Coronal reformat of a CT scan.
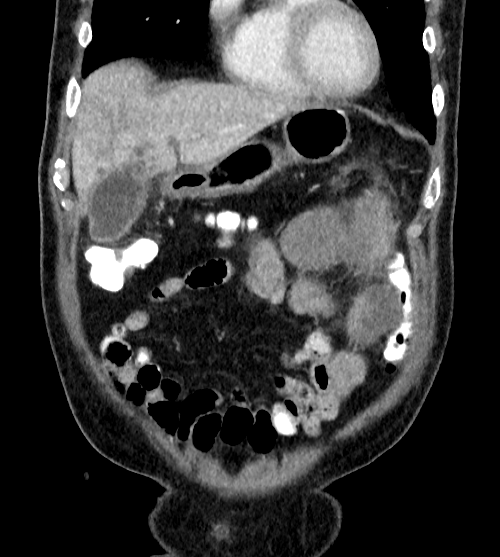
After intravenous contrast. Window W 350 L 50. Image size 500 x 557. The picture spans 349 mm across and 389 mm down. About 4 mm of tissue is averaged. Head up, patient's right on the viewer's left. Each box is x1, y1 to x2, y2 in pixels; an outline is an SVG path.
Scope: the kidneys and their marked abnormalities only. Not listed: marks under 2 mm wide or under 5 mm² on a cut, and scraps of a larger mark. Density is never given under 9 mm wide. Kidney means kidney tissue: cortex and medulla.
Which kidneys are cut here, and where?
The right kidney is not seen on this cut. No left kidney tissue is outlined on this cut, only the focal lesion.
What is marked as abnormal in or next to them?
- 81 mm focal lesion of the left kidney, outline M372 190L377 191L387 202L389 208L390 221L392 224V235L394 241V252L392 259L388 265L383 266L381 270L376 274H371L366 270L358 269L361 267L351 264H343L330 269L305 271L298 269L285 259V254L280 237L284 230L294 220L318 207L339 206L354 202L362 198Z; mean about 55 HU.
- Focal lesion of the left kidney, 45 mm, outline M376 282L396 292L397 296L402 301L400 306L403 313L399 316L392 328L379 337L375 338L372 342L367 344L358 343L355 342V340L347 332L349 318L359 294L366 288L374 285Z; attenuation near 40 HU.